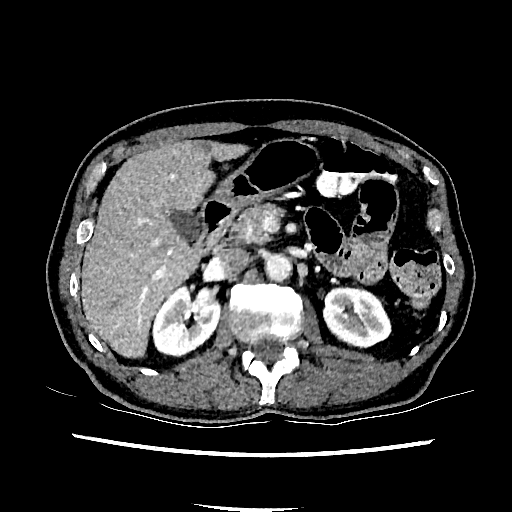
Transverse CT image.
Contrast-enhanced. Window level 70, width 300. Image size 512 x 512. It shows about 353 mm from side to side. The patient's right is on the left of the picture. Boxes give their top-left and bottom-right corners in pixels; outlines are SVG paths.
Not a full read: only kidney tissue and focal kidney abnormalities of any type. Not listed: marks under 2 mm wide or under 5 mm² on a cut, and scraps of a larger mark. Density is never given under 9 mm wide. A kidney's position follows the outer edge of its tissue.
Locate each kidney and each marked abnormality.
Right kidney tissue: x1=151 y1=285 x2=222 y2=358. Left kidney tissue: x1=321 y1=286 x2=393 y2=349.
No focal abnormality is marked in either kidney on this image.